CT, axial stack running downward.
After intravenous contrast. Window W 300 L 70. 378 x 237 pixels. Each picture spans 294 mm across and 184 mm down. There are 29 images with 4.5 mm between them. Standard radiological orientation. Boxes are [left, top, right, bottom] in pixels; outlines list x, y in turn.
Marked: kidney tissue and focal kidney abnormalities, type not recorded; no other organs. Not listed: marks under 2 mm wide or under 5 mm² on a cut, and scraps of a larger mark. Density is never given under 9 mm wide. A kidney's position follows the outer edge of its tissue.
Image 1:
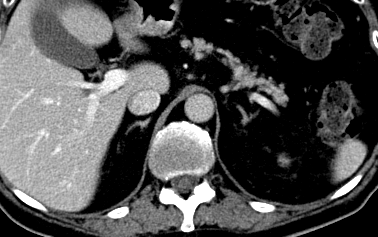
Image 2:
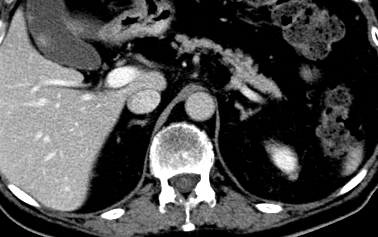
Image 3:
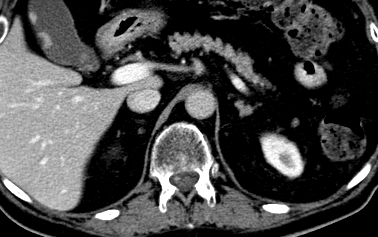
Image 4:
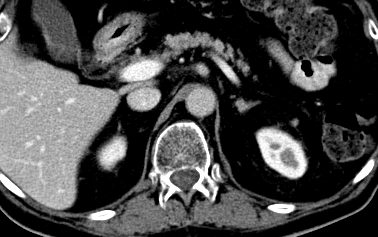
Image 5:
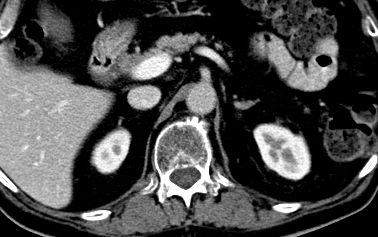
The left kidney comes into view on image 2. Right kidney: first seen on image 4. Image 4: right kidney [97, 134, 128, 170] and left kidney [254, 126, 309, 181]. Images 1 to 5: no focal abnormality recorded.
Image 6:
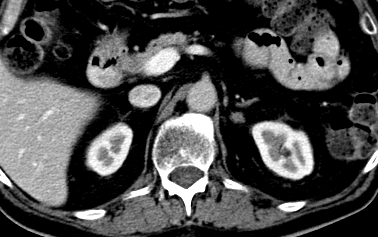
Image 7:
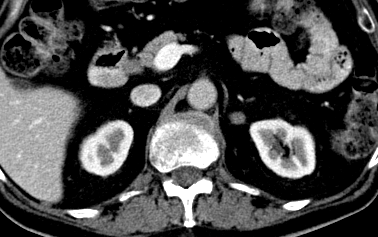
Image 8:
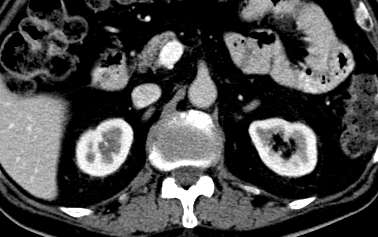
Image 8: right kidney [74, 117, 135, 179] and left kidney [247, 116, 319, 179]. No focal abnormality is marked on images 6 to 8.
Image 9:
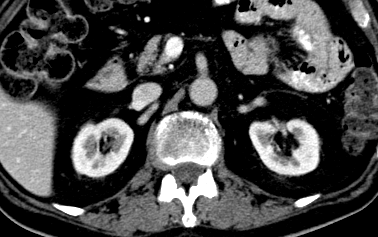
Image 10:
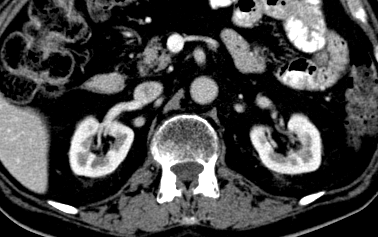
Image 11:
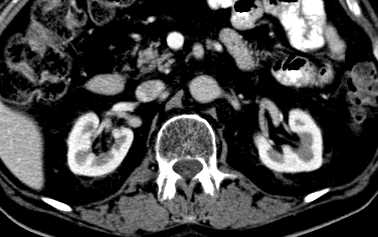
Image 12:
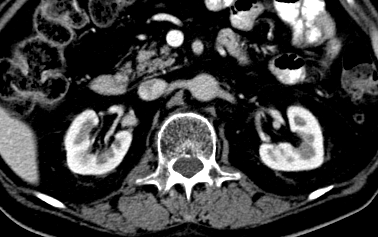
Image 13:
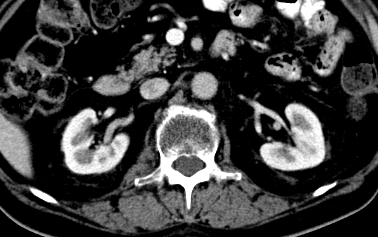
Image 10: right kidney [67, 114, 136, 180] and left kidney [249, 112, 323, 175]. No focal abnormality is marked on images 9 to 13.
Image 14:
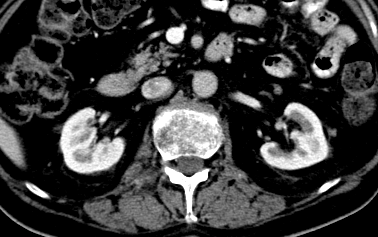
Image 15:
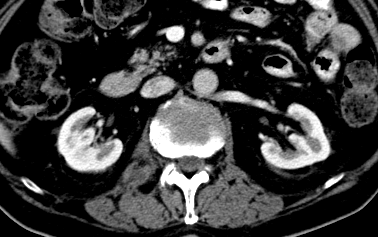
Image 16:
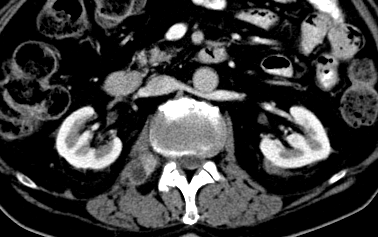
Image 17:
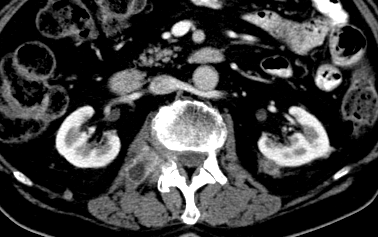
Image 15: right kidney [55, 105, 126, 173] and left kidney [259, 102, 333, 171]. The left kidney shows a focal abnormality that goes on past image 17.
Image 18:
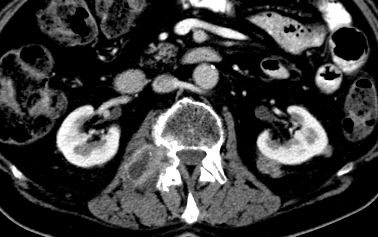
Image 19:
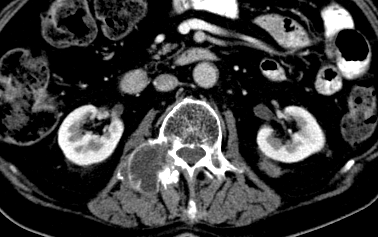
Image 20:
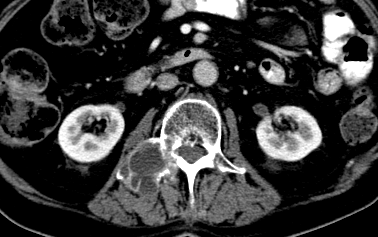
On image 18, right kidney [55, 104, 123, 170] and left kidney outline [291, 105, 298, 105, 305, 108, 320, 121, 327, 134, 328, 145, 323, 152, 305, 162, 296, 165, 283, 165, 264, 155, 258, 149, 257, 138, 267, 129, 270, 135, 275, 140, 278, 140, 278, 142, 281, 145, 282, 145, 285, 141, 286, 142, 287, 140, 291, 139, 294, 135, 294, 132, 301, 128, 298, 122, 287, 113, 287, 108]. Focal abnormality of the left kidney, lateral part, at the junction of the lower pole and interpolar region, 10 mm, seen from image 17 to 19; on image 18 it is at [322, 144, 334, 158]. Focal abnormality of the left kidney, posteromedial interpolar region, 24 mm, on images 16 to 20, widest on image 18 at outline [261, 152, 265, 156, 277, 161, 280, 167, 279, 168, 281, 171, 281, 175, 279, 177, 275, 178, 272, 177, 269, 173, 264, 173, 257, 169, 257, 163, 258, 162, 257, 156, 258, 153]; attenuation near 60 HU, darker than the nearby kidney tissue (about 185 HU).
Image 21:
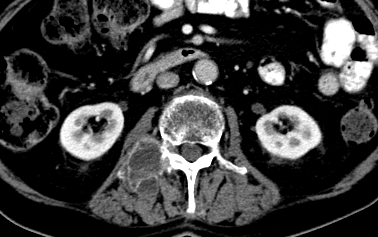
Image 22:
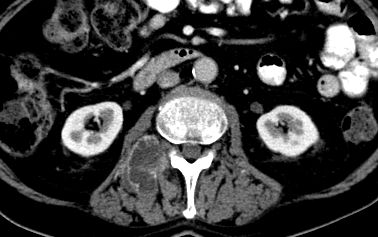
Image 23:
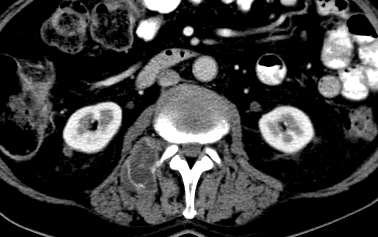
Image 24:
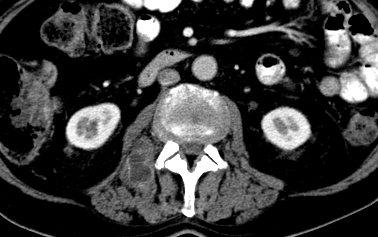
On image 24, right kidney [64, 101, 122, 152] and left kidney [260, 105, 312, 151]. Focal abnormality of the right kidney, posterolateral lower pole, 10 mm, on images 23 to 24, widest on image 23 at [62, 143, 73, 156].
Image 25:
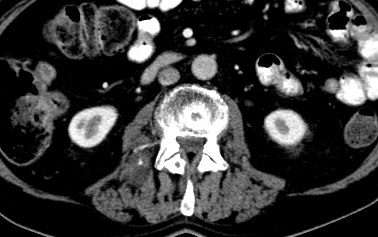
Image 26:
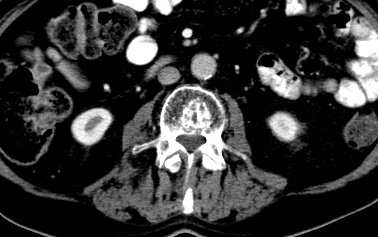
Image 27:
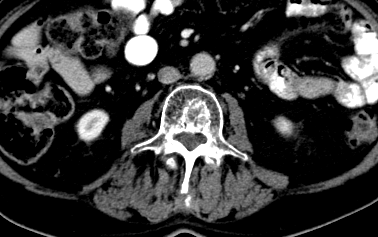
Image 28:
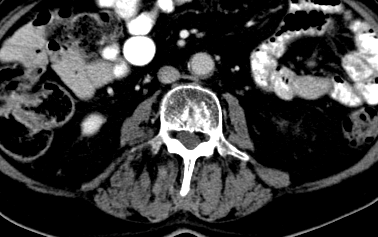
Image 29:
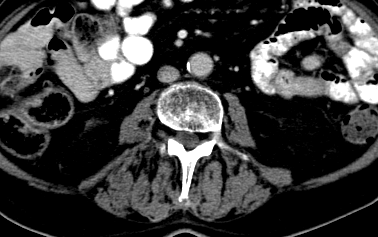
Left kidney: last seen on image 27. The right kidney ends on image 28.
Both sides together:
The right kidney measures about 12 cm from pole to pole (tissue volume about 130 mL), with one marked focal abnormality.
The left kidney measures about 12 cm from pole to pole (tissue volume about 140 mL), with two marked focal abnormalities.